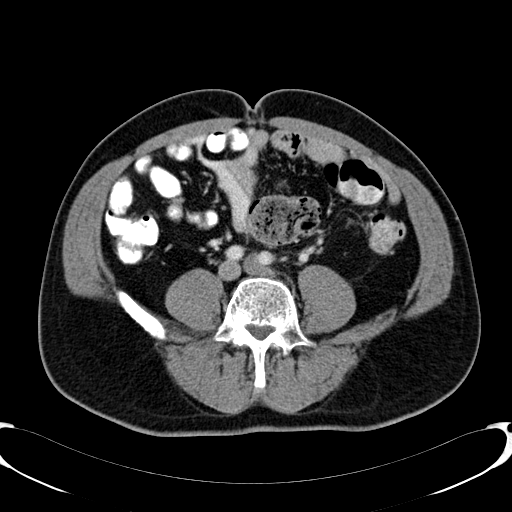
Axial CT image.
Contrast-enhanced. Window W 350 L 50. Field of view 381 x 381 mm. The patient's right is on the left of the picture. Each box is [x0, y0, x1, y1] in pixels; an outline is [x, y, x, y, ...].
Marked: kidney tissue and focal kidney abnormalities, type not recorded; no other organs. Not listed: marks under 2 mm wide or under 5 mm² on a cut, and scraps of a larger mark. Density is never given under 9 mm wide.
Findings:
This slice is about 4 cm below the level of the kidneys and shows no kidney.